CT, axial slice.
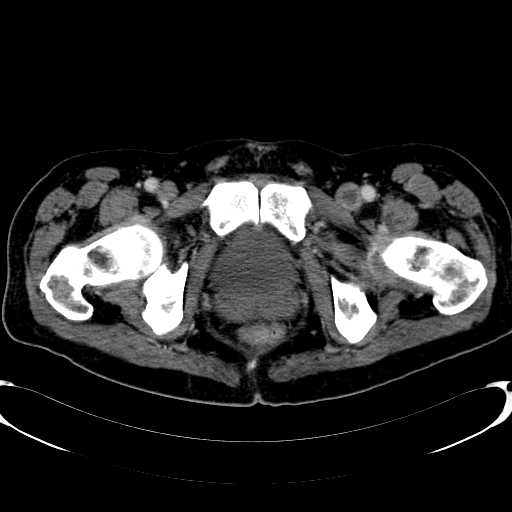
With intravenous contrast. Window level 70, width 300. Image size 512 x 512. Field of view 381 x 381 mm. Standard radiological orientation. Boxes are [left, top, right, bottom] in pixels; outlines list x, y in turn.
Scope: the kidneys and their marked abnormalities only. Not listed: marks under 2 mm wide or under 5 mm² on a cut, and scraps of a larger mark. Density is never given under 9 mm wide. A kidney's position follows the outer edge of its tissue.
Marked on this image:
The slice lies below the level of the kidneys, by about 21 cm; no kidney tissue is cut.